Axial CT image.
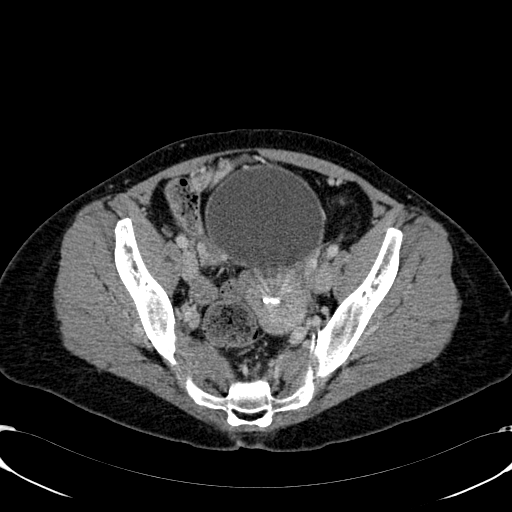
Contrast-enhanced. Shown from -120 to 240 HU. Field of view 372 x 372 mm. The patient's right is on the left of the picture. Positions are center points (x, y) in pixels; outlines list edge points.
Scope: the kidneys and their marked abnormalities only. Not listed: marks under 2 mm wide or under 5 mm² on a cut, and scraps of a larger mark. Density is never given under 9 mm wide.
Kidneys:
The slice lies below the level of the kidneys, by roughly 9 cm; no kidney tissue is cut.